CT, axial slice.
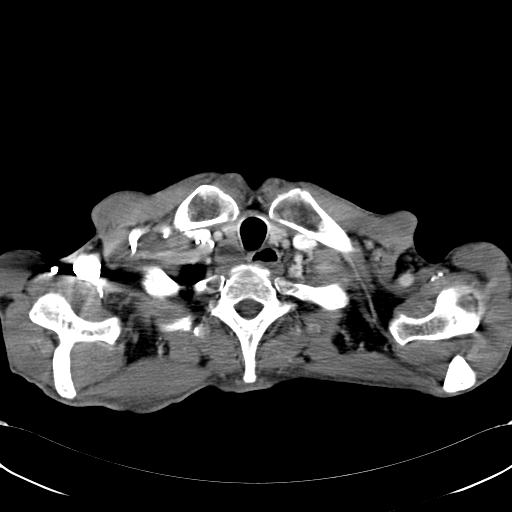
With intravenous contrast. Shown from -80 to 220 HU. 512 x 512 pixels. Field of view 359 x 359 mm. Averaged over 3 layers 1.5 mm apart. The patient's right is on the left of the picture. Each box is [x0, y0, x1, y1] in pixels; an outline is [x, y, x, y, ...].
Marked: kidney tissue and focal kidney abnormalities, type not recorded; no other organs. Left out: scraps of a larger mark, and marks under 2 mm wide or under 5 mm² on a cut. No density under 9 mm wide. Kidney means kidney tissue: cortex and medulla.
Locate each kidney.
The slice lies above the level of the kidney, by roughly 30 cm; no kidney tissue is cut.
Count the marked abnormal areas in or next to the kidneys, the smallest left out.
None.